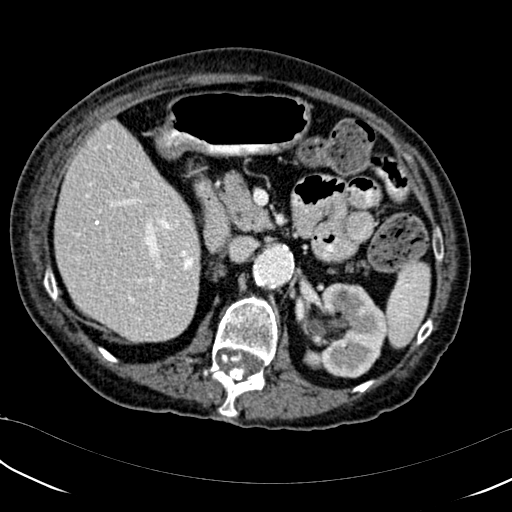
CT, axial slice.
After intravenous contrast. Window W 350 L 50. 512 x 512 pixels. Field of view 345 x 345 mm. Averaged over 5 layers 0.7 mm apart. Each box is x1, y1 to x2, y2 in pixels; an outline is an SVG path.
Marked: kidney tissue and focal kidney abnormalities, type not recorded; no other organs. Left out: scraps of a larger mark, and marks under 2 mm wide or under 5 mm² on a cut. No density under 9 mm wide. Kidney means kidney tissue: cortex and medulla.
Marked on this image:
The right renal fossa holds no kidney. Left kidney x1=304 y1=281 x2=389 y2=380, at the level of its middle third.
8 x 8 mm lesion of the left kidney, anterior part, at x1=337 y1=289 x2=350 y2=303.